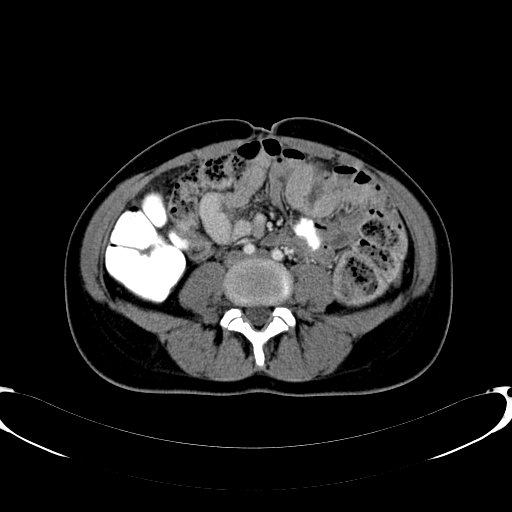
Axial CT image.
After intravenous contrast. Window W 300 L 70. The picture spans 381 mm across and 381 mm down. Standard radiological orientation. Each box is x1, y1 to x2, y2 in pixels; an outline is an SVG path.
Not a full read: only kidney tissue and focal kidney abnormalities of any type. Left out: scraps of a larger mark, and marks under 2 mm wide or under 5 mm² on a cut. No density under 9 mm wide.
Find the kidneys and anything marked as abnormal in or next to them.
This slice is less than 3 cm below the level of the kidneys and shows no kidney.